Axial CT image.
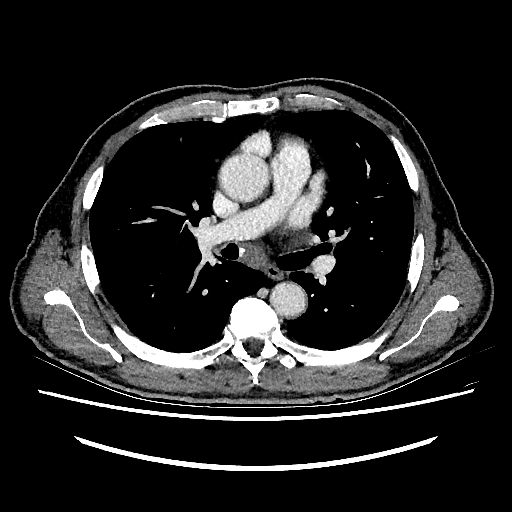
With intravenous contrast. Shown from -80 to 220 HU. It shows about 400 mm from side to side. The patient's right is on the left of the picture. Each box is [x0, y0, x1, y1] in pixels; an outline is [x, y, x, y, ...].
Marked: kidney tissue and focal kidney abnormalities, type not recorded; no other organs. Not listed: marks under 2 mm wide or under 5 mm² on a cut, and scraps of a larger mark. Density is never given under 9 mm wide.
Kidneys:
The slice lies above the level of the kidneys, by about 12 cm; no kidney tissue is cut.